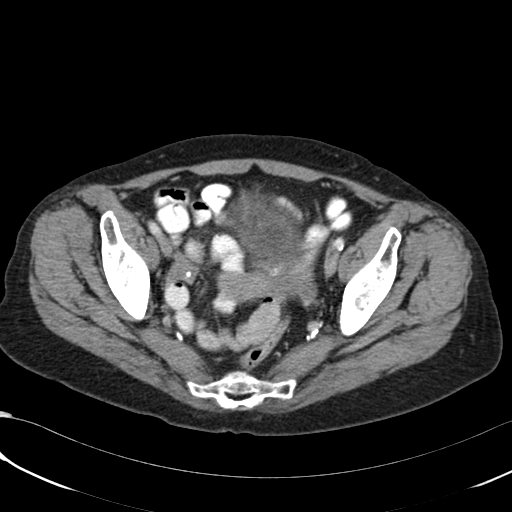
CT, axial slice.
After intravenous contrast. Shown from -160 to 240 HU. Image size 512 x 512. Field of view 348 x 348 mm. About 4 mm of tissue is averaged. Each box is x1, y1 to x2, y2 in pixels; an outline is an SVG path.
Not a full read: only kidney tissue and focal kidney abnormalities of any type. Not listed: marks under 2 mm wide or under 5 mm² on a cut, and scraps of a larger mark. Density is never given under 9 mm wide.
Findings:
The slice lies below the level of the kidneys, by roughly 11 cm; no kidney tissue is cut.